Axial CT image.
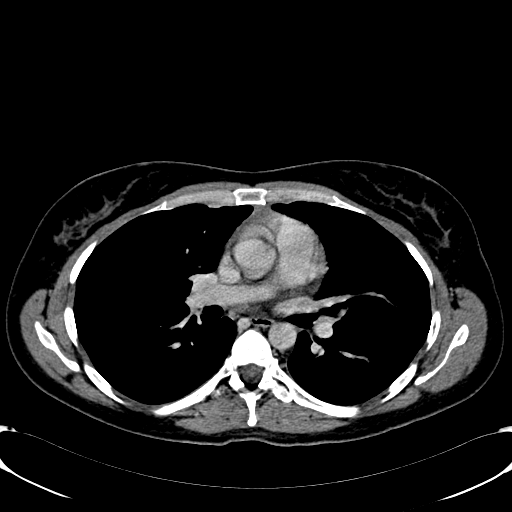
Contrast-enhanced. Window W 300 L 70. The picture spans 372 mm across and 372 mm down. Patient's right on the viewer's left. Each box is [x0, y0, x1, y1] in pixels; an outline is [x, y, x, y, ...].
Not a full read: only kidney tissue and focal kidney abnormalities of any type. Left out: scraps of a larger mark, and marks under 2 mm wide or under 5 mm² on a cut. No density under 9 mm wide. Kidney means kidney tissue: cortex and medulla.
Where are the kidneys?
This slice is roughly 11 cm above the level of the kidneys and shows no kidney.
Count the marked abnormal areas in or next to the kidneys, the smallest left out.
None.